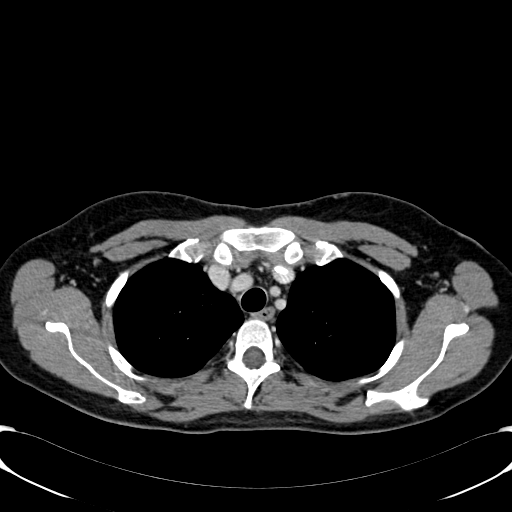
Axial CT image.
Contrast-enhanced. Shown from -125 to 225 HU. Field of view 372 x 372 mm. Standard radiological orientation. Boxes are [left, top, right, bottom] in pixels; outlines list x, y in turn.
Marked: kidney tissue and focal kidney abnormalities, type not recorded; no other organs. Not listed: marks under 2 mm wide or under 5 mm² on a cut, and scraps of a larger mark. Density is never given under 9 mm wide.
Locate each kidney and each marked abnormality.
The slice lies above the level of the kidneys, by about 18 cm; no kidney tissue is cut.